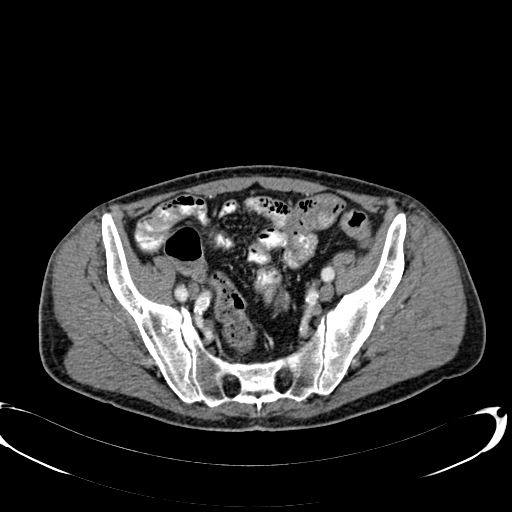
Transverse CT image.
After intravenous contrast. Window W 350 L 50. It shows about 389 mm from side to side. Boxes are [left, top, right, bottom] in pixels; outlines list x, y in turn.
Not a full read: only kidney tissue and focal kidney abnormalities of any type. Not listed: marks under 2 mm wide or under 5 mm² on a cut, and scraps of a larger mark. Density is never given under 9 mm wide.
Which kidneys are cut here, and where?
No kidney is on this slice, which lies roughly 11 cm below the level of the kidney.
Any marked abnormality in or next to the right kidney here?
No.
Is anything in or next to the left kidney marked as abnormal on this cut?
No.